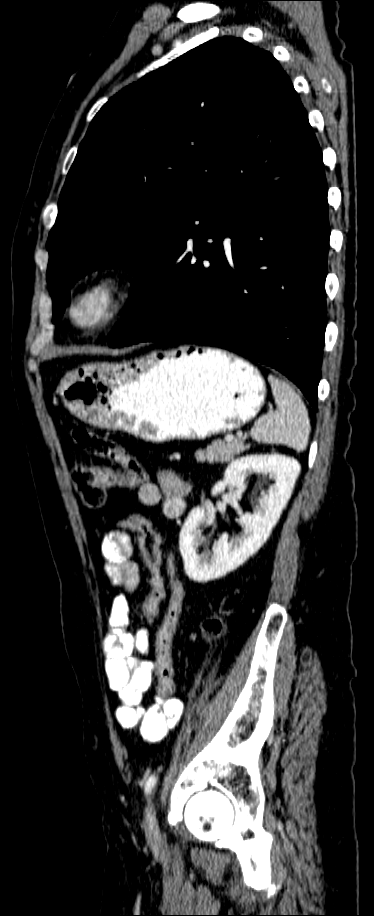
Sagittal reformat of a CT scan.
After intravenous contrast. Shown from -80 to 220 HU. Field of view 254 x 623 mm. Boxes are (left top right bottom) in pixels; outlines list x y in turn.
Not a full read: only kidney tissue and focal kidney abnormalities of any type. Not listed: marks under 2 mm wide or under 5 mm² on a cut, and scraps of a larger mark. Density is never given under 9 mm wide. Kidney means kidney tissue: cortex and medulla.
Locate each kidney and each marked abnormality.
Left kidney tissue: (177 453 303 585).
No lesion is recorded in the left kidney on this cut.